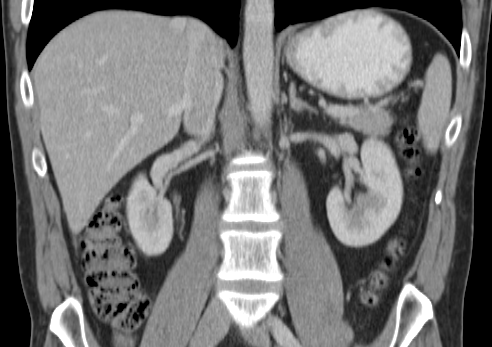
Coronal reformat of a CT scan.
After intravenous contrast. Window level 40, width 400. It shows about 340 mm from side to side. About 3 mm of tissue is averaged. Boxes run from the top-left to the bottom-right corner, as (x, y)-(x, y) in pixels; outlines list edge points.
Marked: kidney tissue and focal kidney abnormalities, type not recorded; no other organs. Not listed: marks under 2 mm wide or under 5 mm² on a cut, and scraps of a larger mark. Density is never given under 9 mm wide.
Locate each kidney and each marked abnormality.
Right kidney tissue: outline (139, 176) (144, 176) (147, 179) (154, 189) (156, 193) (156, 198) (157, 200) (160, 196) (163, 196) (171, 204) (172, 207) (173, 233) (170, 243) (165, 250) (156, 256) (148, 256) (139, 248) (133, 233) (129, 227) (128, 197) (134, 182). Left kidney tissue: outline (374, 135) (390, 146) (395, 165) (402, 180) (402, 204) (395, 220) (378, 239) (363, 247) (352, 247) (340, 241) (336, 236) (332, 226) (329, 223) (329, 216) (327, 212) (326, 202) (327, 197) (331, 191) (338, 188) (343, 192) (347, 206) (349, 208) (351, 208) (359, 200) (360, 195) (364, 195) (371, 189) (366, 178) (363, 175) (362, 145) (369, 137).
No abnormality is recorded in either kidney on this cut.